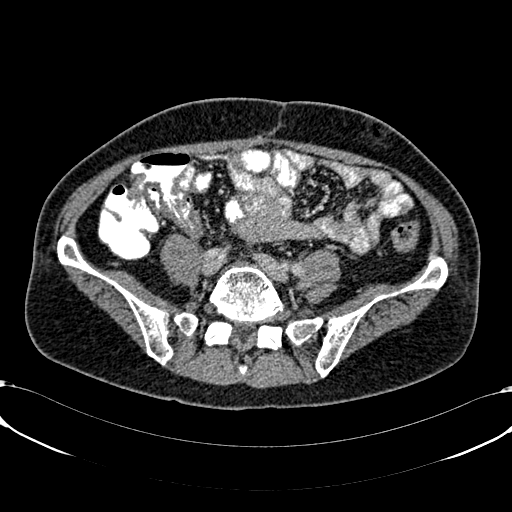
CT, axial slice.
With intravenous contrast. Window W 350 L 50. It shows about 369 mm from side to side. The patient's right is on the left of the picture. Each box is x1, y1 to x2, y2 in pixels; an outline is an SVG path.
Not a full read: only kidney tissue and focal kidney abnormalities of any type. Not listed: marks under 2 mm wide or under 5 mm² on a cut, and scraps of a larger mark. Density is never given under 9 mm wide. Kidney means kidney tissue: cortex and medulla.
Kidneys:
This slice is about 6 cm below the level of the kidneys and shows no kidney.